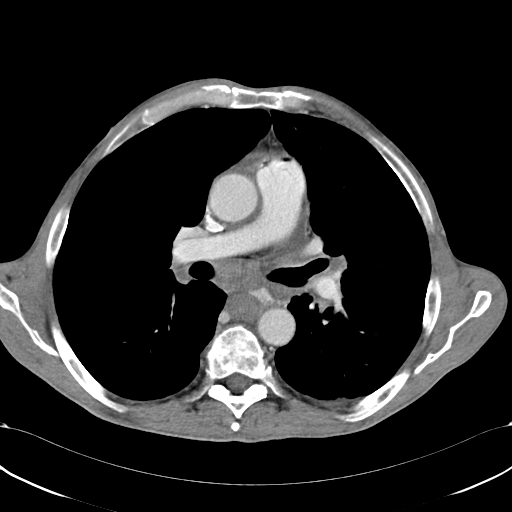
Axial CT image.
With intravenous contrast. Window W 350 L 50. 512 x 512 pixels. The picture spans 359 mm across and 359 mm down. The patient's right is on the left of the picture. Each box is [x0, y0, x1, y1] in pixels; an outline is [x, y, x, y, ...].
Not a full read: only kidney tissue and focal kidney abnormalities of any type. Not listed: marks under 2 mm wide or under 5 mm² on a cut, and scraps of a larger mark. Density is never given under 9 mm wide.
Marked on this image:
This slice is about 18 cm above the level of the kidney and shows no kidney.